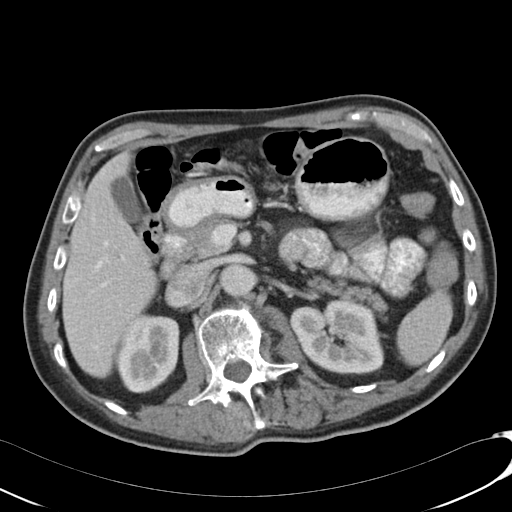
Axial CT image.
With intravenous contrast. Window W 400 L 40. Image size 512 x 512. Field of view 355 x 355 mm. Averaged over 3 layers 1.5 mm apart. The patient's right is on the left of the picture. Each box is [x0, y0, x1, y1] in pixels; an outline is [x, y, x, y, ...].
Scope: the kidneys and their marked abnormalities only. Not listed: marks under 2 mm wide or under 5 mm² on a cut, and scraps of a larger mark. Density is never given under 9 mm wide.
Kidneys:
Right kidney [117, 315, 181, 395], at the level of its upper pole. Left kidney tissue: [290, 299, 386, 374]; the slice crosses its interpolar region.
No focal abnormality is marked in either kidney on this image.